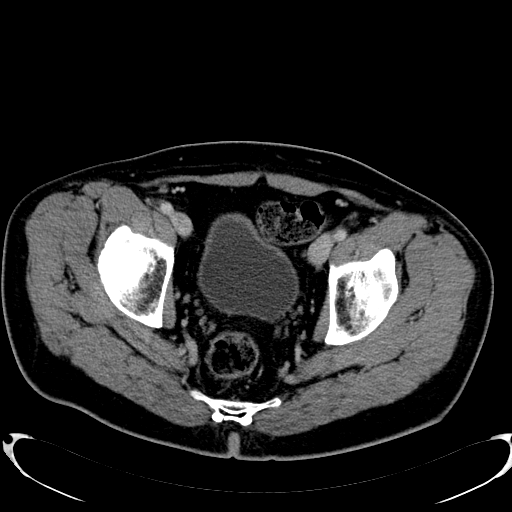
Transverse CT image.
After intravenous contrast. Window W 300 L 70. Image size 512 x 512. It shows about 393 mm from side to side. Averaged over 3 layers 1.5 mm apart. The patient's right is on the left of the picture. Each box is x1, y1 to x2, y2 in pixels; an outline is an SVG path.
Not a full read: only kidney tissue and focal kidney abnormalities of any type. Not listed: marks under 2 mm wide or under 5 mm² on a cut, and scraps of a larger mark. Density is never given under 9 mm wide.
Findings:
The slice lies below the level of the kidneys, by about 14 cm; no kidney tissue is cut.